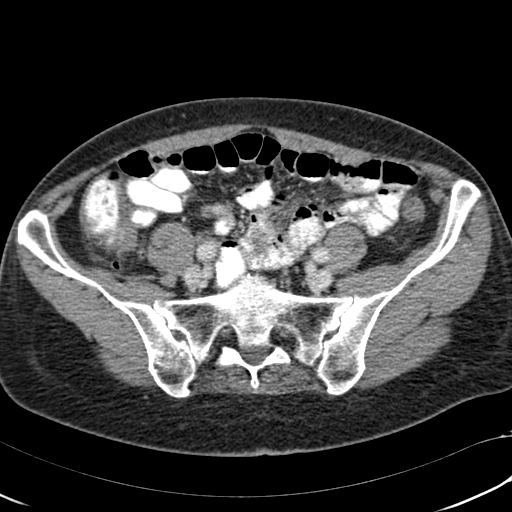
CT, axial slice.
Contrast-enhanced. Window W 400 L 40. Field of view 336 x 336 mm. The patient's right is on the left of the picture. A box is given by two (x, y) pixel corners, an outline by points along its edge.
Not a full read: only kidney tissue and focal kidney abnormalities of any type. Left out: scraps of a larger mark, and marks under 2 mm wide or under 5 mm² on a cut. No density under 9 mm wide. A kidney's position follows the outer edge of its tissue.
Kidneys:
This slice is roughly 7 cm below the level of the kidneys and shows no kidney.